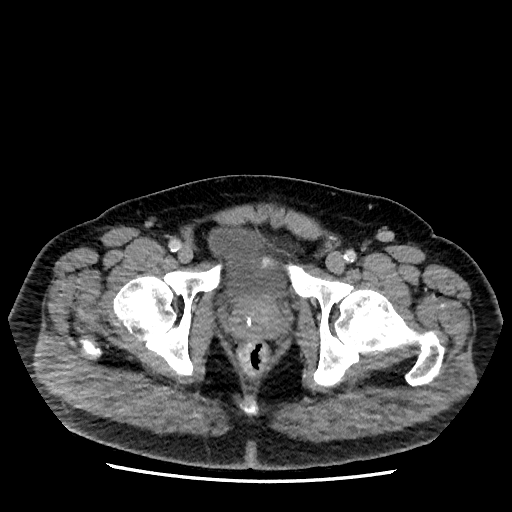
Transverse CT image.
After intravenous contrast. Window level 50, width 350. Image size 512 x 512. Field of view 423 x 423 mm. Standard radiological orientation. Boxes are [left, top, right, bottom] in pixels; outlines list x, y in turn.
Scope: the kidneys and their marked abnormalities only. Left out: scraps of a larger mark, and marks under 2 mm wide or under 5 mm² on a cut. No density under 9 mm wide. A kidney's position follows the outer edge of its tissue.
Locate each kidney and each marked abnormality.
This slice is roughly 15 cm below the level of the kidneys and shows no kidney.